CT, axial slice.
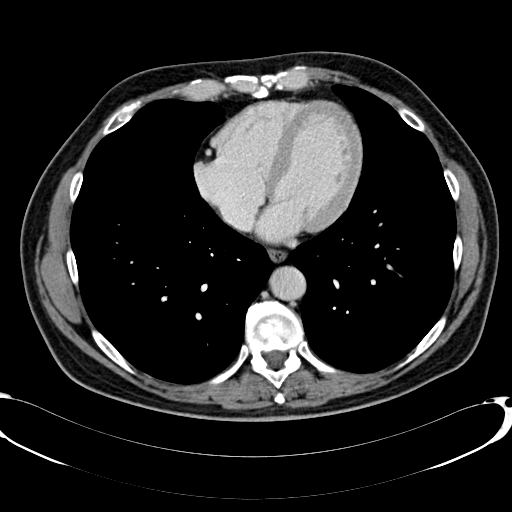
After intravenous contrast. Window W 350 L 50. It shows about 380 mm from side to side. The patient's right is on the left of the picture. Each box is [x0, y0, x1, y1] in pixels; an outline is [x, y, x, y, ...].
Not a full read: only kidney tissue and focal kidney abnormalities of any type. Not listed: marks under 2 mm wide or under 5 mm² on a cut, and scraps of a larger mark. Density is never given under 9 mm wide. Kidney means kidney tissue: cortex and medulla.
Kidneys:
The slice lies above the level of the kidneys, by about 6 cm; no kidney tissue is cut.